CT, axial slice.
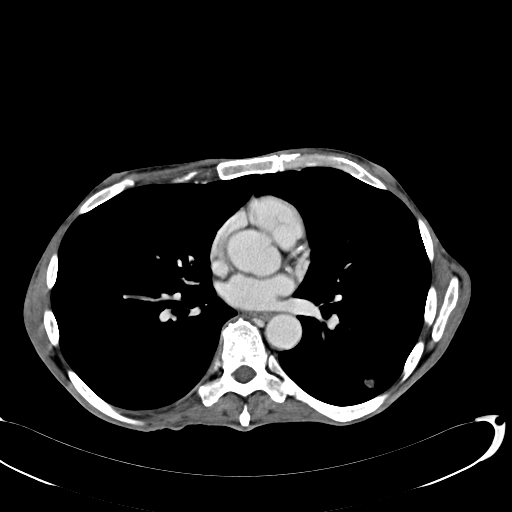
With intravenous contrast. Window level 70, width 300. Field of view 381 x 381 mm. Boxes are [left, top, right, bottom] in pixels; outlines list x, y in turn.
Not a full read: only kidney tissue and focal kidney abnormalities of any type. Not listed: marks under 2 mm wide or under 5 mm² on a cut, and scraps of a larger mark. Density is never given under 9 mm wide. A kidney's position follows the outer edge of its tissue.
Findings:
No kidney is on this slice, which lies roughly 17 cm above the level of the kidney.